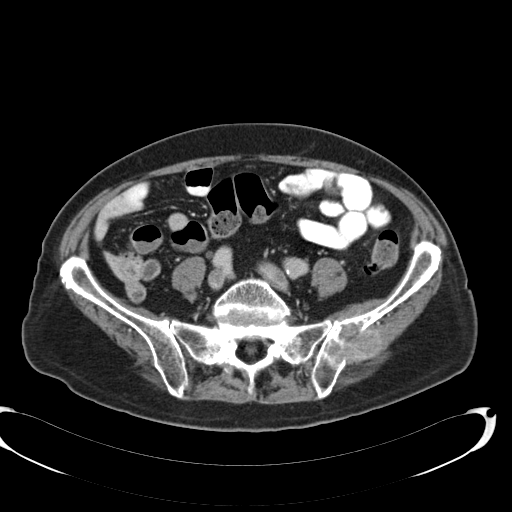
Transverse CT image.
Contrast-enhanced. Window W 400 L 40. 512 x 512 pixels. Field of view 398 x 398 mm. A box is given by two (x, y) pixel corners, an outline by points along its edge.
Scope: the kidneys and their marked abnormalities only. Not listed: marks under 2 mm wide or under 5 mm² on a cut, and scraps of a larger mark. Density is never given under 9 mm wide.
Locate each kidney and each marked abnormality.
This slice is roughly 7 cm below the level of the kidneys and shows no kidney.